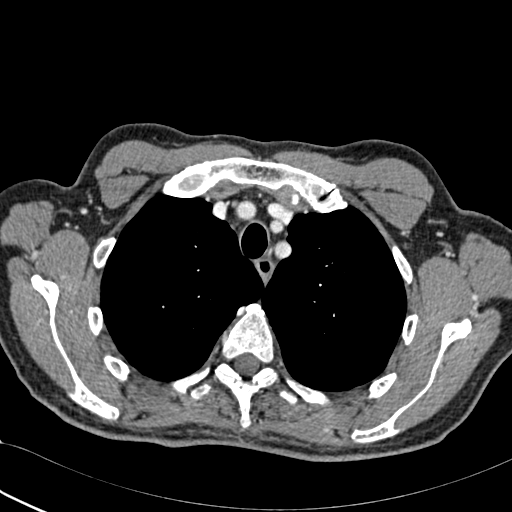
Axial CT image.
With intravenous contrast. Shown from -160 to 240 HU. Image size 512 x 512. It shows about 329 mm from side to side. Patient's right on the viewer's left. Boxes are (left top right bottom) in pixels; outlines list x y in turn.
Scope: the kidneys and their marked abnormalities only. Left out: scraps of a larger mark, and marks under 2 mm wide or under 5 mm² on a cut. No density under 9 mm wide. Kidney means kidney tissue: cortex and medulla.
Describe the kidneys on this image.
The slice lies above the level of the kidney, by about 22 cm; no kidney tissue is cut.